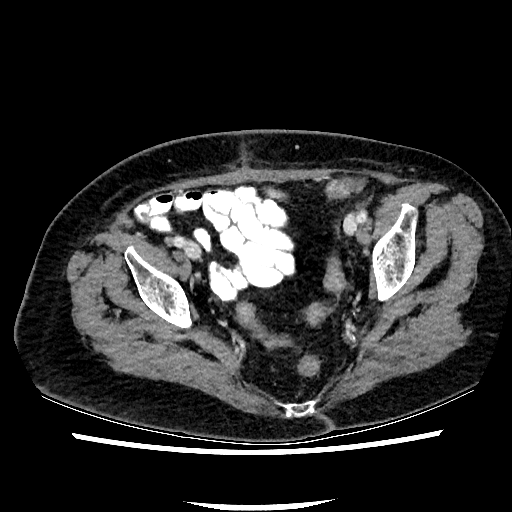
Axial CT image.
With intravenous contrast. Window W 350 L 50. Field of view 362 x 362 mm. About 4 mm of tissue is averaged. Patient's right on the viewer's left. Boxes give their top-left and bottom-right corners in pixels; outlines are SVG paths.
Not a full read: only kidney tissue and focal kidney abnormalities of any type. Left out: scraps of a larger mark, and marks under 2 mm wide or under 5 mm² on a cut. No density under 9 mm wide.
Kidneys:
The slice lies below the level of the kidneys, by roughly 12 cm; no kidney tissue is cut.